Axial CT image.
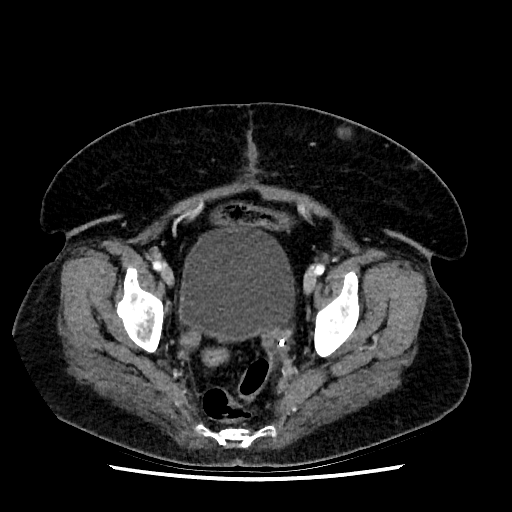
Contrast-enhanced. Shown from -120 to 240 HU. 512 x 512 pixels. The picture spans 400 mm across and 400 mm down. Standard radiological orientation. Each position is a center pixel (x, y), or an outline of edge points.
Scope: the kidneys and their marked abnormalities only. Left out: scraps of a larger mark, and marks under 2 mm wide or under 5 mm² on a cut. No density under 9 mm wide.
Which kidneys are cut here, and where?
No kidney is on this slice, which lies roughly 11 cm below the level of the kidneys.
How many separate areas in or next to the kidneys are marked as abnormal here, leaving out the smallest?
None.